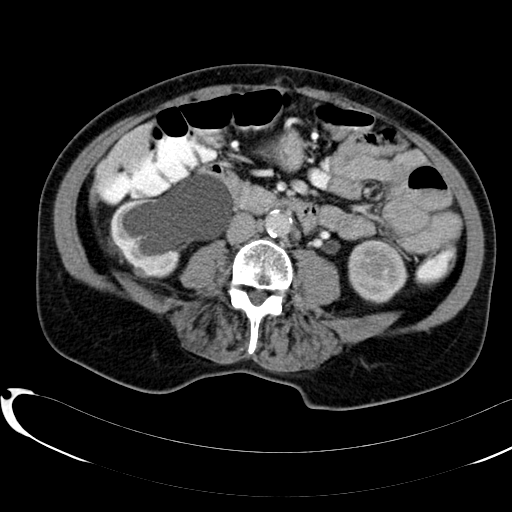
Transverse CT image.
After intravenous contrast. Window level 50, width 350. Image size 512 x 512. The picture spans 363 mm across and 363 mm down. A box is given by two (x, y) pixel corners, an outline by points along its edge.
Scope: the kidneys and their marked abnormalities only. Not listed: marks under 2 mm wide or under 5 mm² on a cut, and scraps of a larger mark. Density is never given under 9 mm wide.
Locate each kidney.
Right kidney tissue: outline (140, 200) (148, 201) (139, 204) (130, 212) (125, 220) (125, 231) (129, 236) (138, 240) (140, 249) (148, 256) (160, 256) (169, 253) (177, 254) (176, 267) (169, 274) (162, 277) (148, 277) (143, 269) (139, 267) (134, 268) (126, 259) (119, 248) (115, 246) (112, 238) (113, 214) (114, 215) (120, 208) (125, 206) (126, 203) (129, 203) (129, 201). Left kidney tissue: outline (372, 240) (384, 241) (385, 243) (392, 245) (396, 250) (398, 250) (401, 254) (403, 261) (405, 262) (406, 271) (408, 272) (408, 278) (406, 279) (405, 285) (403, 286) (401, 291) (397, 292) (388, 302) (385, 303) (372, 303) (361, 298) (351, 286) (350, 279) (348, 278) (348, 261) (350, 260) (351, 252) (357, 245) (363, 243) (364, 241), cut through its lower pole.
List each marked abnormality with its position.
- Lesion of the right kidney, posterior part, 11 by 6 mm, at (132, 266)-(148, 279).
No focal abnormality is marked in the left kidney on this image.